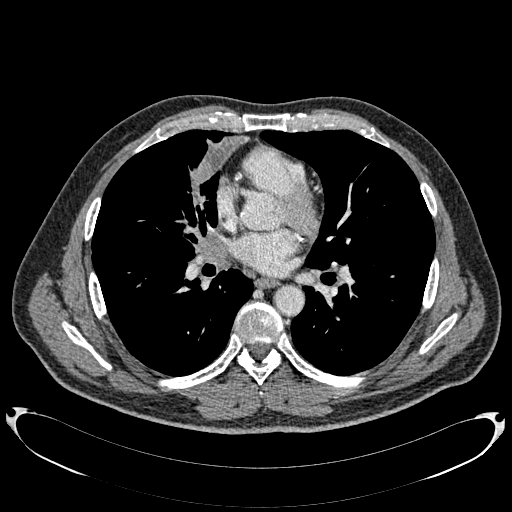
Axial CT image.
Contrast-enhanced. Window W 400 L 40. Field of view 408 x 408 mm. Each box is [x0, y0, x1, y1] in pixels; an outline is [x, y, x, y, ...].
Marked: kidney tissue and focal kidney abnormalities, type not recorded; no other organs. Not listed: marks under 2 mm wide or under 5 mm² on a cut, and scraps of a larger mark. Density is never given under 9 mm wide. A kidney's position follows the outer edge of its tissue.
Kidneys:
No kidney is on this slice, which lies about 16 cm above the level of the kidneys.